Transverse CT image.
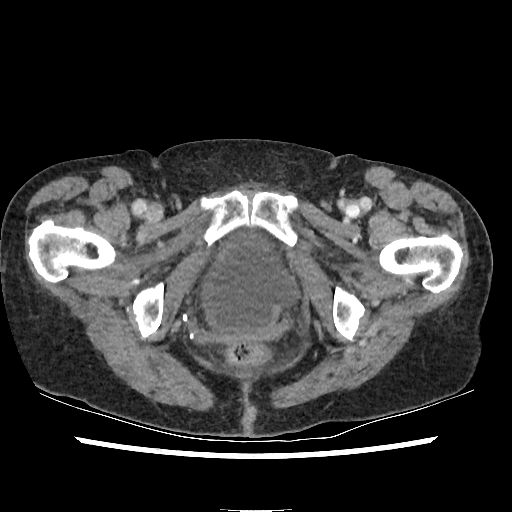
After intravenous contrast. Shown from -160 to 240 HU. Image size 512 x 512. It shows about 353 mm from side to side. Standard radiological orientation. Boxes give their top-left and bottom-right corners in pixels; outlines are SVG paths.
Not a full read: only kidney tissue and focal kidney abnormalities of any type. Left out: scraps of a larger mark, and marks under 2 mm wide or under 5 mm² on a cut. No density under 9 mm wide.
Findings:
This slice is roughly 18 cm below the level of the kidneys and shows no kidney.